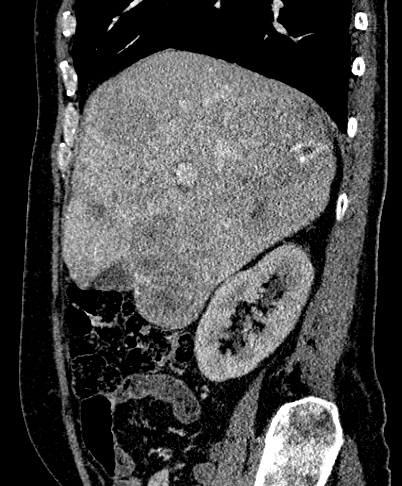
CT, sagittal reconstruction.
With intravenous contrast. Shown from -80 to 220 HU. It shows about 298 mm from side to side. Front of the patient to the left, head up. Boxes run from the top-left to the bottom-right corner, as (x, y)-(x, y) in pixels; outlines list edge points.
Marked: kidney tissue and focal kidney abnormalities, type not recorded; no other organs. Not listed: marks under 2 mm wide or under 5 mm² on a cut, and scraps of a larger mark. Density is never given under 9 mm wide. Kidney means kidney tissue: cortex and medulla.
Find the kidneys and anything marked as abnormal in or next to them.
Right kidney tissue: (193, 241)-(315, 384).
The right kidney shows no marked focal abnormality here.